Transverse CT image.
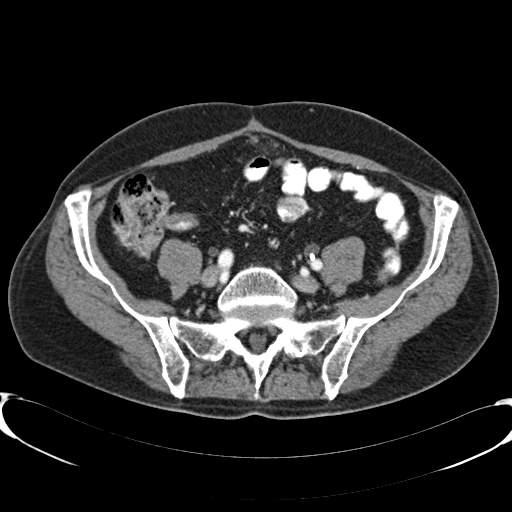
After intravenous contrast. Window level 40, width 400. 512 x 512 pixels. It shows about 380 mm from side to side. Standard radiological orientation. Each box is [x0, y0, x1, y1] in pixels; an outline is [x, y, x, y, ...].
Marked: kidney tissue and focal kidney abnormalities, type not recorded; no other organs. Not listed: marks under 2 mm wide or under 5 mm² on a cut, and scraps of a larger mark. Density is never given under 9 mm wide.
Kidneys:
No kidney is on this slice, which lies roughly 9 cm below the level of the kidneys.